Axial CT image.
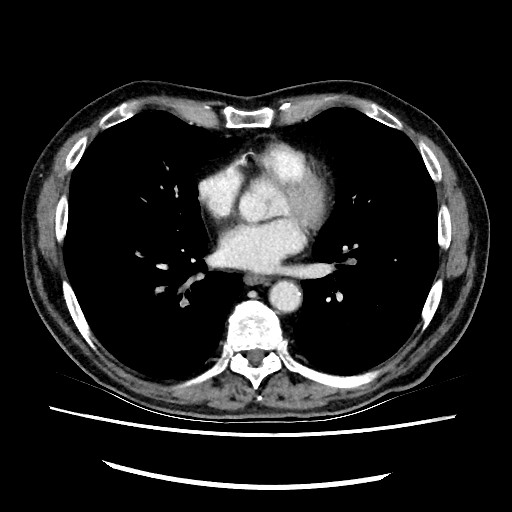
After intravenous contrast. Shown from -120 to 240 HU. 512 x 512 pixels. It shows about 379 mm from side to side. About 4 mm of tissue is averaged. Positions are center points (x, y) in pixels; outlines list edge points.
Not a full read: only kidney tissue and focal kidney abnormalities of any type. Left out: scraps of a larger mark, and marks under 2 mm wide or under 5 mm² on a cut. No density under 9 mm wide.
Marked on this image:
No kidney is on this slice, which lies roughly 12 cm above the level of the kidneys.